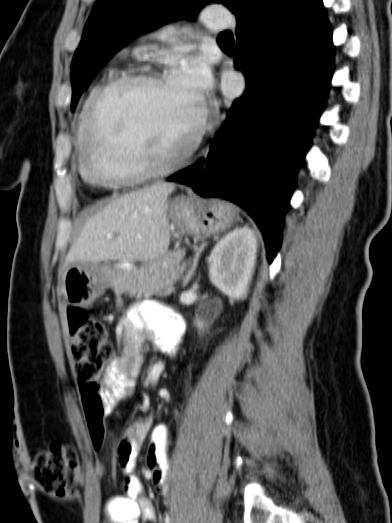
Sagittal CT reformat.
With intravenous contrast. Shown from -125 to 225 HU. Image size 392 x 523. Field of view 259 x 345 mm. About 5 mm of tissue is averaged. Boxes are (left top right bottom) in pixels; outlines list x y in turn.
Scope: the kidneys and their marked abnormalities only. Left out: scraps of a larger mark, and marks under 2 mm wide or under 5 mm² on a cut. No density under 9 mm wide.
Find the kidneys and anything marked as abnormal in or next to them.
Left kidney tissue: (206 225 260 302).
The left kidney shows no marked focal abnormality here.